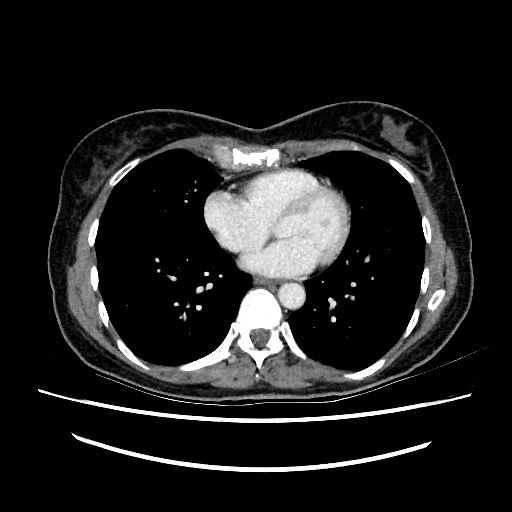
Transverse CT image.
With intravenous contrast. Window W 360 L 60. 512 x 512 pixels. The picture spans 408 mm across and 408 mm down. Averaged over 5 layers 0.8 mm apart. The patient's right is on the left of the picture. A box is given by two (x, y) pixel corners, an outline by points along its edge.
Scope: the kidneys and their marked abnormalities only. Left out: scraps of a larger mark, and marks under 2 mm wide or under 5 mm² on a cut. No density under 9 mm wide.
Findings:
This slice is about 9 cm above the level of the kidneys and shows no kidney.